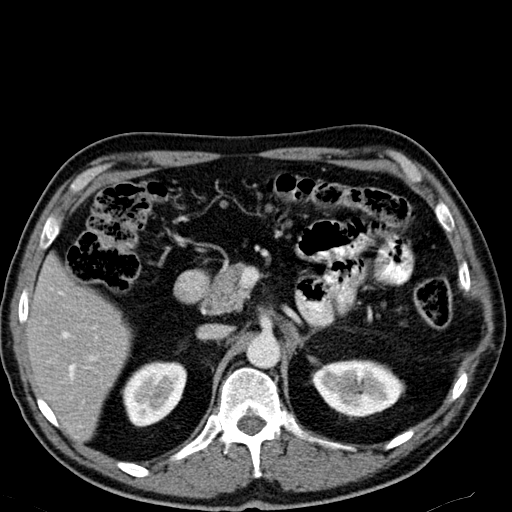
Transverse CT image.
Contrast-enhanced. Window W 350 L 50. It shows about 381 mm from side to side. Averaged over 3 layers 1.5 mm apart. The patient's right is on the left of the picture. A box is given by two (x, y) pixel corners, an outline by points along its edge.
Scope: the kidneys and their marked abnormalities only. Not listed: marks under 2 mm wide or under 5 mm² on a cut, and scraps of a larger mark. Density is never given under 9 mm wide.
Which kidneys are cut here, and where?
Right kidney (123, 361)-(188, 429); the slice crosses its upper pole. Left kidney tissue: (311, 358)-(404, 419), at the level of its upper pole.
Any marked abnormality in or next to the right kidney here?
No. The right kidney shows no marked lesion here.
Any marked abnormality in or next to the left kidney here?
None to list on this cut.